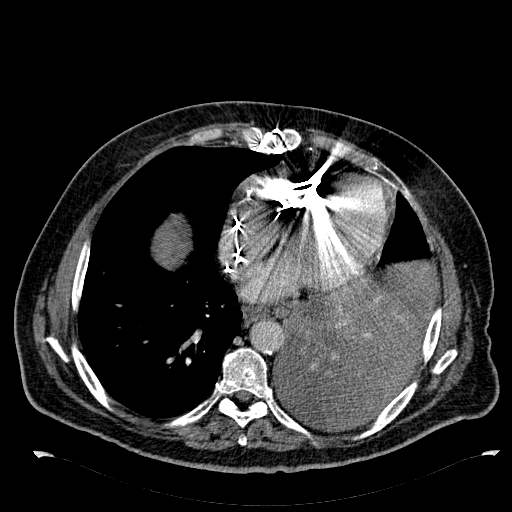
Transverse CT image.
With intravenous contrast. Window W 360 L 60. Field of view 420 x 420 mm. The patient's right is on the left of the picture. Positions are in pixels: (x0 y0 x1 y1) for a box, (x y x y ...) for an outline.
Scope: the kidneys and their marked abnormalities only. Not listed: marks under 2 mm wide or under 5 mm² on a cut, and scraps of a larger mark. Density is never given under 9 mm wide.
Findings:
This slice is about 11 cm above the level of the kidneys and shows no kidney.